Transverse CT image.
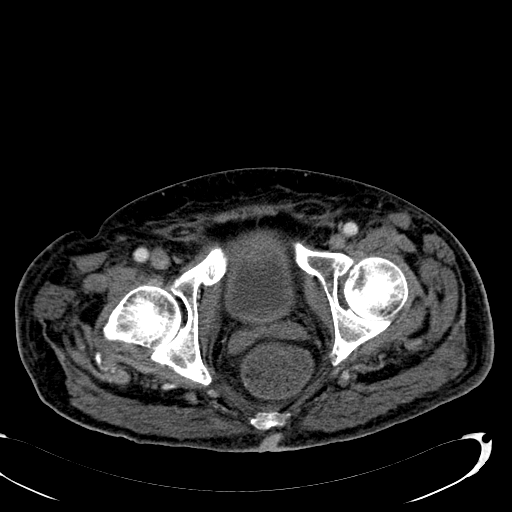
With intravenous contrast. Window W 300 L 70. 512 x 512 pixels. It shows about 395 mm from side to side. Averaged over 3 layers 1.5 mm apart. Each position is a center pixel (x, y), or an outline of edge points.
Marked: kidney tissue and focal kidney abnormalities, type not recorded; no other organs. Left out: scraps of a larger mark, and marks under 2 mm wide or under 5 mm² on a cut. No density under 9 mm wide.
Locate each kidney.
The slice lies below the level of the kidneys, by about 13 cm; no kidney tissue is cut.
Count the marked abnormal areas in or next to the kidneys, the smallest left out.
None.